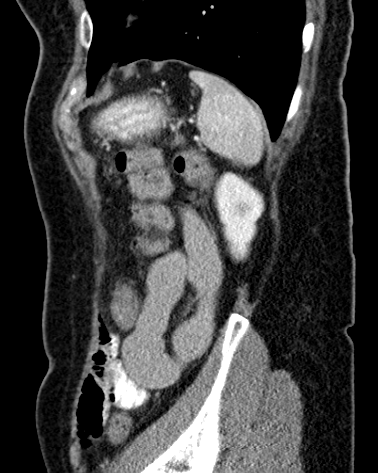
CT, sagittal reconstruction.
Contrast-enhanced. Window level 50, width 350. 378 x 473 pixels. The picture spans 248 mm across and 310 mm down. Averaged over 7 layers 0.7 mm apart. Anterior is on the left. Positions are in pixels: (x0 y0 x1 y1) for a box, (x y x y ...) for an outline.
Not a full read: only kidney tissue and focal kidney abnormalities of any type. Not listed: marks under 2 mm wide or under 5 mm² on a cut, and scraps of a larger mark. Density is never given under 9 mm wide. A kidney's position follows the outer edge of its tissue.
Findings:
Left kidney tissue: outline (227 172 237 175 242 180 250 184 263 199 263 210 255 224 256 228 254 231 254 237 249 244 249 248 246 254 243 257 233 257 230 255 229 253 231 247 226 239 224 228 219 219 219 210 215 203 215 198 218 192 218 183).
No focal abnormality is recorded in the left kidney on this cut.